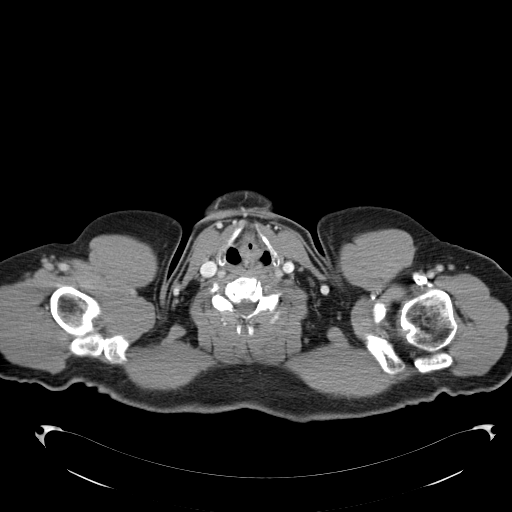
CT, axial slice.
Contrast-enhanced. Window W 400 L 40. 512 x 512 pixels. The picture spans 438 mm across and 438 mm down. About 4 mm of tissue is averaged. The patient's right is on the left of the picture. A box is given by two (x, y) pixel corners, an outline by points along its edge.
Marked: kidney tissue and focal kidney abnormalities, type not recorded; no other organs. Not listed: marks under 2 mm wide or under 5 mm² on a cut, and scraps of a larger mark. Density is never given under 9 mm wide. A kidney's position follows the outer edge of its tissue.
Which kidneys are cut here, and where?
The slice lies above the level of the kidneys, by roughly 31 cm; no kidney tissue is cut.
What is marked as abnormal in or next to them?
None.